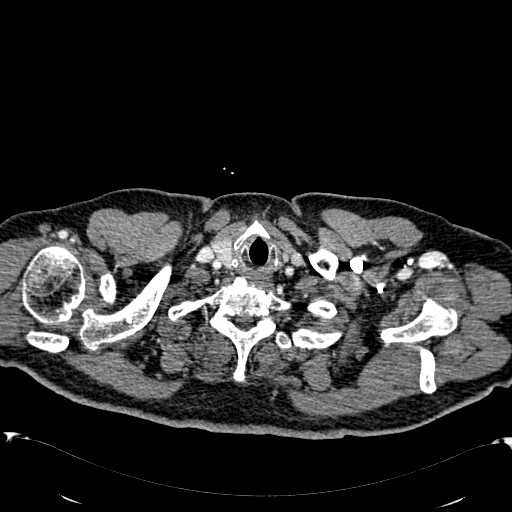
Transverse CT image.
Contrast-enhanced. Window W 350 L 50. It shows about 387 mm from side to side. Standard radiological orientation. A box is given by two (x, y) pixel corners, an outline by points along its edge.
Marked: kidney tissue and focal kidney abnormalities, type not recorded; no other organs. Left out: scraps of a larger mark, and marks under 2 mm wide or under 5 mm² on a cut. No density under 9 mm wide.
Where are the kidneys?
The slice lies above the level of the kidneys, by about 26 cm; no kidney tissue is cut.
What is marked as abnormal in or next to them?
None.